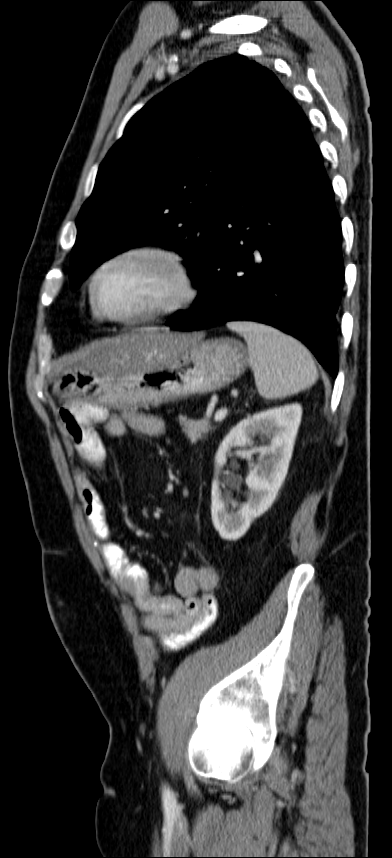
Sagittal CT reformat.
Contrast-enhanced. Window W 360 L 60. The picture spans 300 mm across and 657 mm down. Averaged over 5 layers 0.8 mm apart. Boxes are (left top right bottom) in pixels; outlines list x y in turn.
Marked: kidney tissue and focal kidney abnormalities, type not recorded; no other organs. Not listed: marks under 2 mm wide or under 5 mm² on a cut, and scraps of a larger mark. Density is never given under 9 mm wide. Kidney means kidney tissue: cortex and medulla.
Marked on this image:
Left kidney tissue: (209 401 304 544).
The left kidney shows no marked abnormality here.